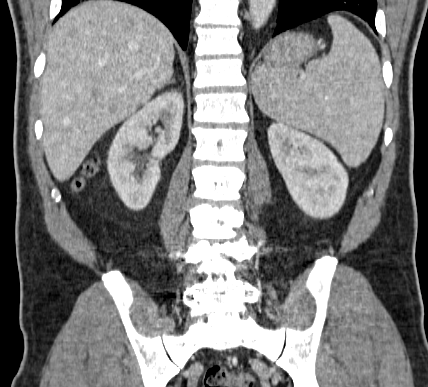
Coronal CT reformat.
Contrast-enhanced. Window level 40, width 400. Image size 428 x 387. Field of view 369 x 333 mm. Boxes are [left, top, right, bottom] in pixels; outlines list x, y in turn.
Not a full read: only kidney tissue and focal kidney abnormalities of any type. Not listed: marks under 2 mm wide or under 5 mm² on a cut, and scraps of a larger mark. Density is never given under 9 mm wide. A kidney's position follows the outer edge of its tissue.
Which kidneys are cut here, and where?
Right kidney [106, 90, 186, 213]. Left kidney [266, 120, 350, 220].
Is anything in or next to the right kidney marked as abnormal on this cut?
No. No focal abnormality is recorded in the right kidney on this cut.
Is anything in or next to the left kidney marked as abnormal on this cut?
None to list on this cut.